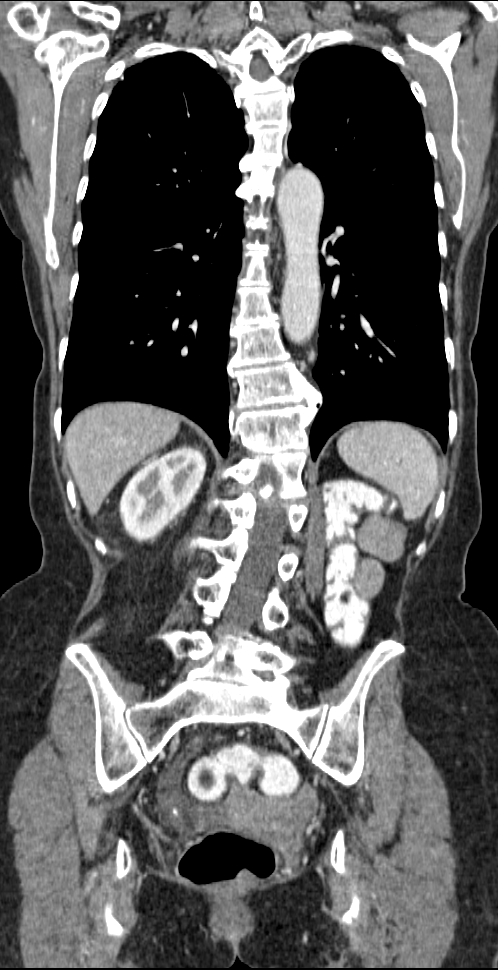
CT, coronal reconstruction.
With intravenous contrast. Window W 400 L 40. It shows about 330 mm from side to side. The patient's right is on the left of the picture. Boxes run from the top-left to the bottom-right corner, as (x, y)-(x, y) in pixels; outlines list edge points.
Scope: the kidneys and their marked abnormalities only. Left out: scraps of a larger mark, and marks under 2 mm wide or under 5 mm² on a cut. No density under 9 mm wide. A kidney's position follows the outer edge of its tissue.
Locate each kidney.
Right kidney tissue: (119, 444)-(208, 541). The left kidney is not seen on this cut.
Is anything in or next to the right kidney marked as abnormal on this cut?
None to list on this cut.
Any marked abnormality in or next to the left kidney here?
No.